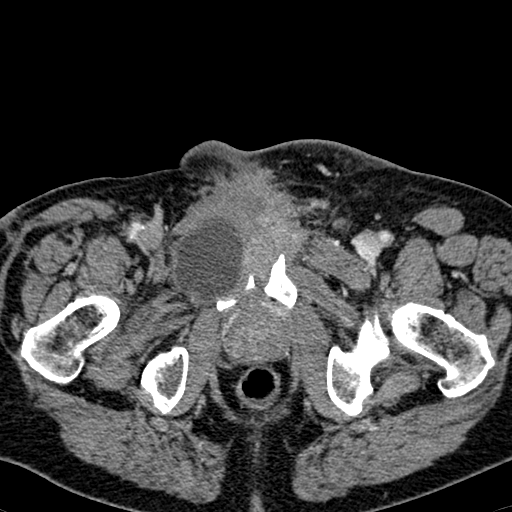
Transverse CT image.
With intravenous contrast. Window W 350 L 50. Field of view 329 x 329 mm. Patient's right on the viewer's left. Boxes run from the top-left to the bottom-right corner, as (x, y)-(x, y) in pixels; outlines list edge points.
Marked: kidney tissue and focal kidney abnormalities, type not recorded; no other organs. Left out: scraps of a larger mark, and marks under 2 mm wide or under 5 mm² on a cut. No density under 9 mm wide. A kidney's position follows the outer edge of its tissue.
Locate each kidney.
No kidney is on this slice, which lies about 18 cm below the level of the kidneys.
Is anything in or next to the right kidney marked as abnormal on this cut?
No.
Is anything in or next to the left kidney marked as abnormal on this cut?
No.